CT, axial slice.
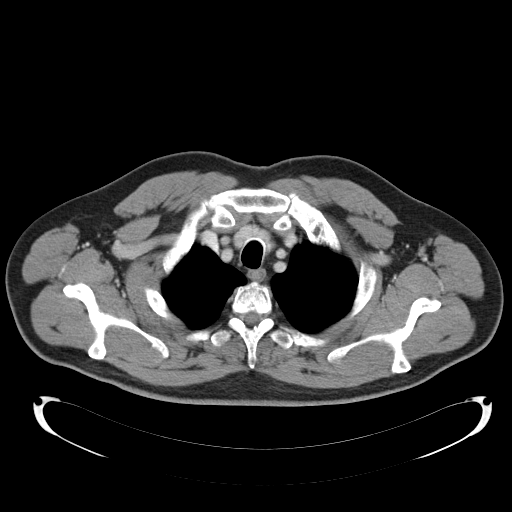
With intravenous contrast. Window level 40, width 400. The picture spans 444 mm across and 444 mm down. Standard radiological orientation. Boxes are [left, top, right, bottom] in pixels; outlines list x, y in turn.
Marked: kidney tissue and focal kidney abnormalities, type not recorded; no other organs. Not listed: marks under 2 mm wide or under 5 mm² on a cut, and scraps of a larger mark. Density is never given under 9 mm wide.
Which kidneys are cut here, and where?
No kidney is on this slice, which lies roughly 27 cm above the level of the kidneys.
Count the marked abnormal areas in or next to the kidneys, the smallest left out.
None.